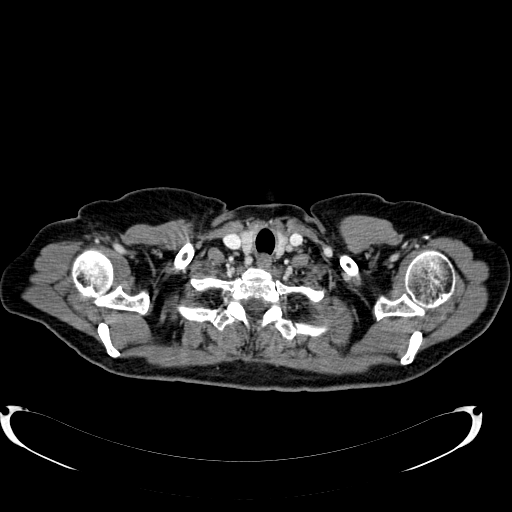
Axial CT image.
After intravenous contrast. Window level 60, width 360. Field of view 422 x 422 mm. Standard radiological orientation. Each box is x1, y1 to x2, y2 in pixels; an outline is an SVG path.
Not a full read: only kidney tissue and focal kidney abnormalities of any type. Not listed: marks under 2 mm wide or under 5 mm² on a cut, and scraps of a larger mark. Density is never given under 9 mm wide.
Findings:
The slice lies above the level of the kidneys, by about 23 cm; no kidney tissue is cut.